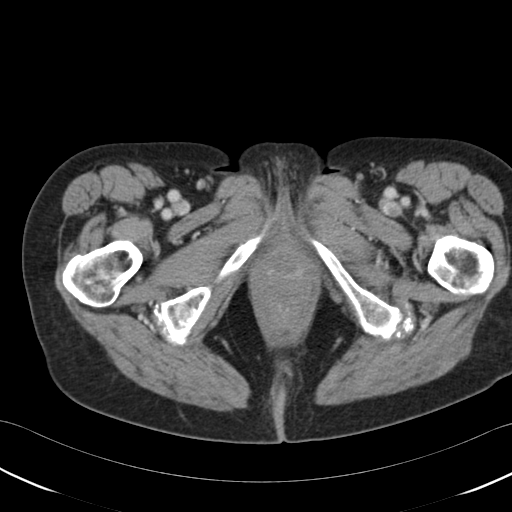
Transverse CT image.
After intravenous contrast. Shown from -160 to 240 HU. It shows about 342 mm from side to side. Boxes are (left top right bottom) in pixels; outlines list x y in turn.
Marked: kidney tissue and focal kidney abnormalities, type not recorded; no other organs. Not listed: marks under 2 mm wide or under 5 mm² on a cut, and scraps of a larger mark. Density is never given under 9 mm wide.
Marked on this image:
No kidney is on this slice, which lies roughly 18 cm below the level of the kidneys.